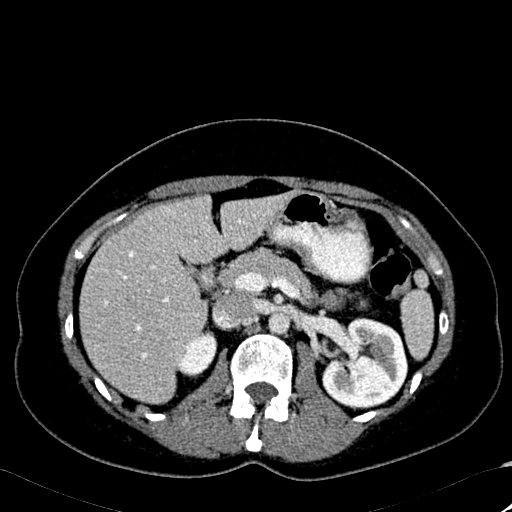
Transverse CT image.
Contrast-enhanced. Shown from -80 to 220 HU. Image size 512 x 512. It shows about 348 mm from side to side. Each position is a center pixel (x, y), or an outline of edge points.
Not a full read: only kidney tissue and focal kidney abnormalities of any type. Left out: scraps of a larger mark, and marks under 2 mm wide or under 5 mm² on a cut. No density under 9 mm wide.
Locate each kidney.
Right kidney tissue: outline (206, 334) (210, 334) (215, 338) (216, 352) (213, 360) (204, 371) (196, 375) (187, 375) (179, 366) (179, 363) (190, 344) (197, 337), cut through its upper pole. Left kidney tissue: outline (358, 319) (375, 320) (393, 328) (402, 340) (408, 365) (406, 379) (398, 391) (387, 401) (370, 407) (351, 407) (336, 401) (328, 394) (324, 388) (323, 383) (323, 375) (329, 366) (333, 363) (340, 365) (347, 373) (351, 373) (354, 364) (361, 357) (374, 357) (374, 353) (370, 351) (368, 344) (366, 342) (364, 342) (360, 345) (356, 344) (349, 332) (350, 324), at the level of its mid portion.
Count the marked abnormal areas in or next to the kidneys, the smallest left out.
None.
No focal abnormality is recorded in either kidney on this cut.